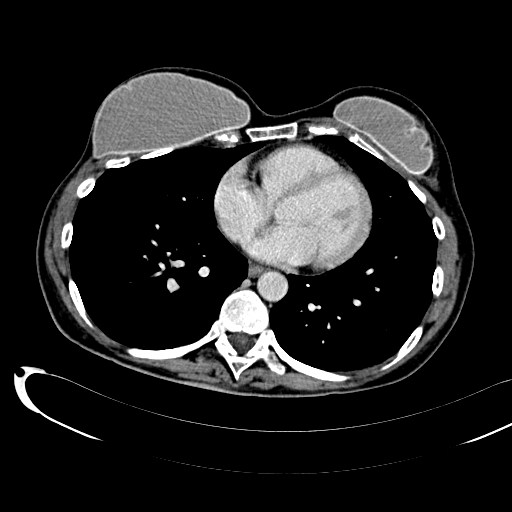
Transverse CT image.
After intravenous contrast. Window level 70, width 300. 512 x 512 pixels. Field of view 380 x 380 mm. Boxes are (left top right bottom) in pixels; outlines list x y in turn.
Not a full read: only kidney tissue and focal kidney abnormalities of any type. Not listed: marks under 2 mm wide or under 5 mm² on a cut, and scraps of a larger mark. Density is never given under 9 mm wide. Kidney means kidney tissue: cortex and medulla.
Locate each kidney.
No kidney is on this slice, which lies about 7 cm above the level of the kidneys.
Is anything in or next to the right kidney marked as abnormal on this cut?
No.
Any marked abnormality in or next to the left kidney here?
No.